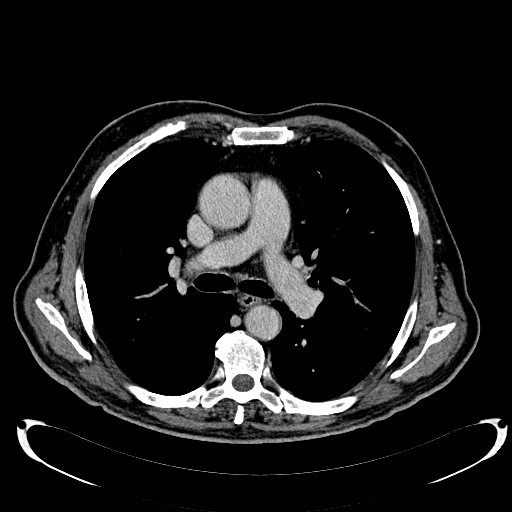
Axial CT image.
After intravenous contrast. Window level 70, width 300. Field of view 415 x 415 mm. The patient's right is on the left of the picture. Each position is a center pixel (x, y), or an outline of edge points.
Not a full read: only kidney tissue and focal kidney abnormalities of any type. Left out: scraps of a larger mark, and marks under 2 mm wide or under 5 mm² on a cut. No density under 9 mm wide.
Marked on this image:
No kidney is on this slice, which lies about 19 cm above the level of the kidneys.